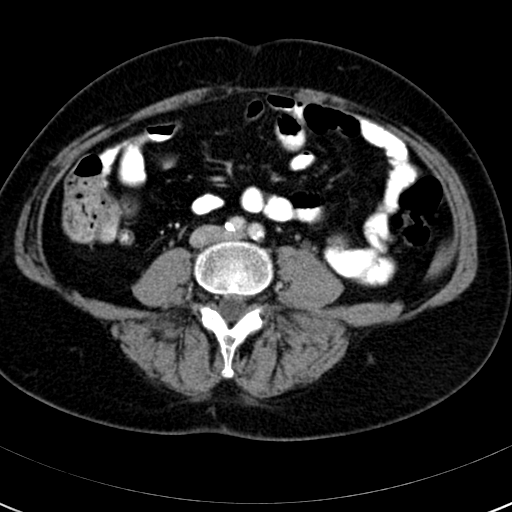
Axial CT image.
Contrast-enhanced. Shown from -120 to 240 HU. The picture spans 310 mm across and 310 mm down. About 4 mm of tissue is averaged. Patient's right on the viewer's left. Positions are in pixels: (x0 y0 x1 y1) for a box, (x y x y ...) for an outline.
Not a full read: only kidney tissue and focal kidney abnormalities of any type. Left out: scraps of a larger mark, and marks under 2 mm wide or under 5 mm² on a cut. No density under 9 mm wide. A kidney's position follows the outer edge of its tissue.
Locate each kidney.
This slice is about 4 cm below the level of the kidneys and shows no kidney.
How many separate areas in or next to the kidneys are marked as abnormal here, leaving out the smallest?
None.